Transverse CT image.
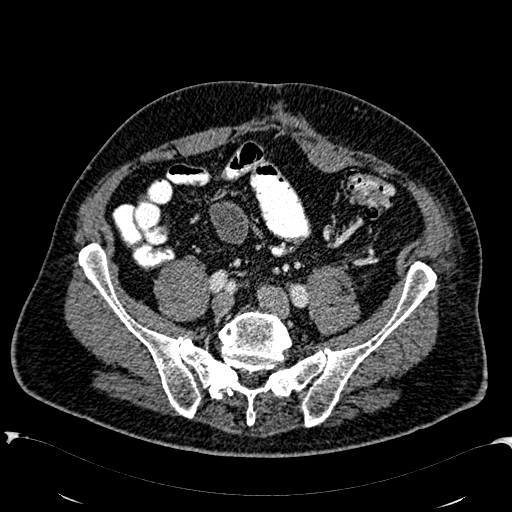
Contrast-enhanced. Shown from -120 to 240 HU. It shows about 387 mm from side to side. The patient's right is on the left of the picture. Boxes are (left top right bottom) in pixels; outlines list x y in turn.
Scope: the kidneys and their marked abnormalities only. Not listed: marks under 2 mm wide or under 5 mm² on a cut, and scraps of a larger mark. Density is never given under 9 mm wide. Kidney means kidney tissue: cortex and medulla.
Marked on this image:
No kidney is on this slice, which lies roughly 8 cm below the level of the kidneys.